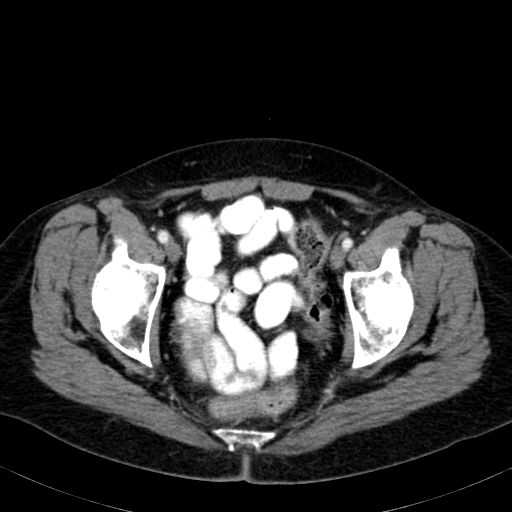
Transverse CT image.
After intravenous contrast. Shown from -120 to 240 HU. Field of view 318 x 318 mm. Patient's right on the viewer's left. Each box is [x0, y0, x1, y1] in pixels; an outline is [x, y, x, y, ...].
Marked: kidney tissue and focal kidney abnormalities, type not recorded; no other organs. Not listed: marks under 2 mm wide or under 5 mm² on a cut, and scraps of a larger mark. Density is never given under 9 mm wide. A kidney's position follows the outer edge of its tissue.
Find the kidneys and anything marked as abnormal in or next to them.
The slice lies below the level of the kidneys, by roughly 17 cm; no kidney tissue is cut.